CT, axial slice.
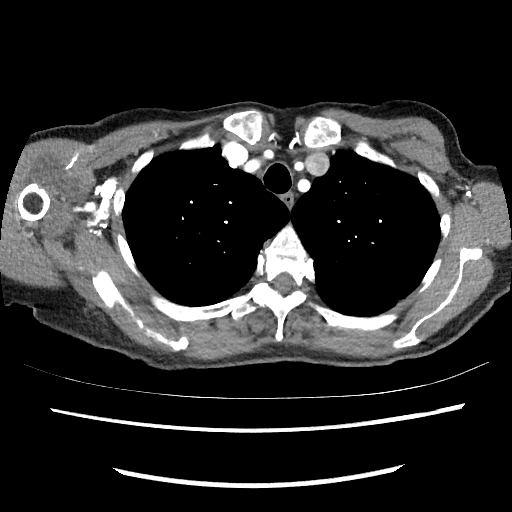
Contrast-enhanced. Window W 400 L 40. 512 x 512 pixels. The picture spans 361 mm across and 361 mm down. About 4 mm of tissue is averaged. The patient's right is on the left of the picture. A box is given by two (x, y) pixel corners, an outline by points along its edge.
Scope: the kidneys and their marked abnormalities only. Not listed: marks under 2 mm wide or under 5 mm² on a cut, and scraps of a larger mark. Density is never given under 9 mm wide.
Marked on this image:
No kidney is on this slice, which lies about 18 cm above the level of the kidneys.